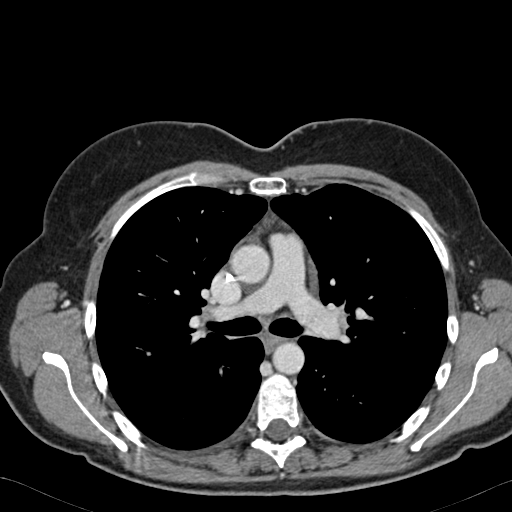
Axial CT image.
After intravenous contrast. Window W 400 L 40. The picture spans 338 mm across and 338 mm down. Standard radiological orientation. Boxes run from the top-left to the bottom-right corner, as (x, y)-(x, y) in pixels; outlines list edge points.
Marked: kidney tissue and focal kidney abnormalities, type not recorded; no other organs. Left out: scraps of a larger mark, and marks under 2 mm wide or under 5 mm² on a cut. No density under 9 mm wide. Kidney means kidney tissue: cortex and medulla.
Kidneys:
The slice lies above the level of the kidneys, by roughly 14 cm; no kidney tissue is cut.